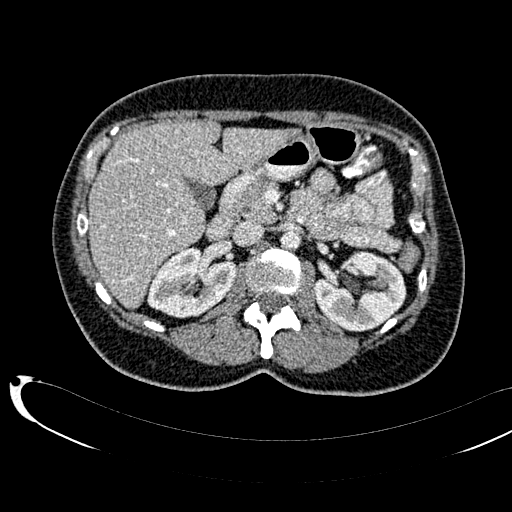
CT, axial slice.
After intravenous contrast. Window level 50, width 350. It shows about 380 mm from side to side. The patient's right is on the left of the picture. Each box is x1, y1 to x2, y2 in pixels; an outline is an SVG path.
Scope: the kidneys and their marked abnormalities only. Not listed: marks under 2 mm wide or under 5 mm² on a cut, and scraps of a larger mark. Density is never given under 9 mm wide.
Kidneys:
Right kidney tissue: outline M190 249H198L200 251V256L202 259L200 260L201 262H197L204 263V268H209L219 265L222 264V262H234L233 264H236V275L230 289L222 299L198 315L178 317L152 308L148 302V294L152 282L157 273L166 263L175 256Z. Left kidney tissue: outline M361 253L373 255L392 264L401 273L406 289V295L401 306L392 316L385 321L376 326L368 328L365 331H352L343 328L337 323H335L322 311L317 301L316 285L319 281L325 280L334 285L338 289L348 292L354 300L360 302L363 301V298L367 292L380 293L383 289L380 286L379 278L375 275L363 274L359 272L353 267L351 263V256Z, cut through its middle third.
No focal abnormality is marked in either kidney on this image.